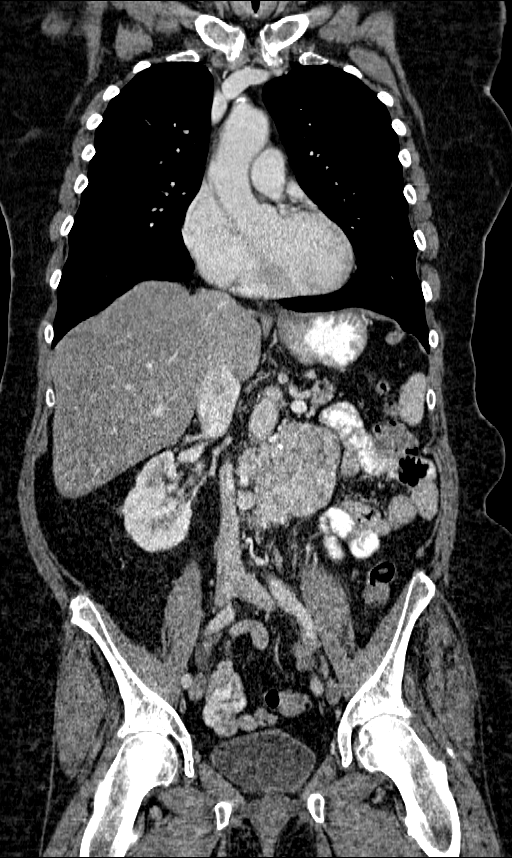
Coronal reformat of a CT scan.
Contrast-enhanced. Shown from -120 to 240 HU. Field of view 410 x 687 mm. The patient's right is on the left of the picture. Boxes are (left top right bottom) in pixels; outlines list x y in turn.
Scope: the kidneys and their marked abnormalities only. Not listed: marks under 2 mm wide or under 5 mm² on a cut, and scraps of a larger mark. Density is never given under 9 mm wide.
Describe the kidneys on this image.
The right renal parenchyma is at (123 447 192 553). The left kidney is absent.
The right kidney shows no marked abnormality here.